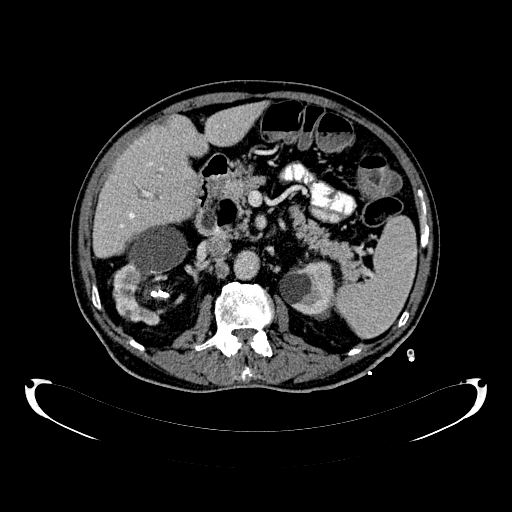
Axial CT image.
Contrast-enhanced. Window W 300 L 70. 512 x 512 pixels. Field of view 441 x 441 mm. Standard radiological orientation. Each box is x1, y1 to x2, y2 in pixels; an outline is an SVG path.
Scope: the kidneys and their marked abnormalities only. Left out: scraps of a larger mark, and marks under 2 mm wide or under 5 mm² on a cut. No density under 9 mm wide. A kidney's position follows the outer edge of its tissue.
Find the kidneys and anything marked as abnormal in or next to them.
Right kidney tissue: outline M130 262L136 270L147 275L154 274L153 277H146L141 282L140 288L135 295L136 301L141 307L158 315L160 320L155 325H147L144 322H136L132 320V313L127 309L125 311L124 315L118 311L113 294L119 295L121 293L124 295L131 296L133 293L127 288H122L121 292L117 290L113 292L114 275L116 273L117 275Z. Left kidney tissue: outline M317 260L327 262L332 266L334 296L332 308L331 310H328H327L330 311L326 314L328 318H319L305 315L290 306L300 302L312 290L311 279L306 274H300L292 271L296 267Z, cut through its upper pole.
0.5 x 0.4 cm lesion of the right kidney, lateral part, at x1=113 y1=289 x2=121 y2=296.
Right renal lesion, at x1=120 y1=308 x2=133 y2=323; seen only at its margin on this cut.
Right renal lesion, at x1=120 y1=287 x2=134 y2=297; seen only at its margin on this cut.
5.4 x 4.1 cm lesion of the right kidney, outline M155 225H170L180 230L187 239L188 246L185 257L182 262L174 268L162 273L146 275L135 270L134 267L128 261V238L133 233L142 232L146 228Z; average density 20 HU, close to water in density.
Lesion of the left kidney, medial part, 3.0 x 2.8 cm, at x1=278 y1=271 x2=313 y2=306; attenuation near 0 HU, near water density, darker than the nearby kidney tissue (about 90 HU).